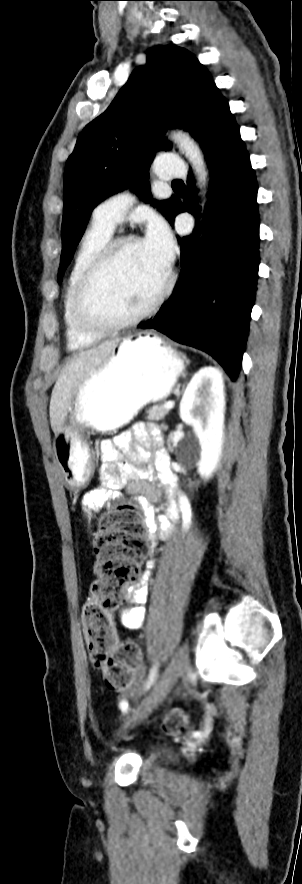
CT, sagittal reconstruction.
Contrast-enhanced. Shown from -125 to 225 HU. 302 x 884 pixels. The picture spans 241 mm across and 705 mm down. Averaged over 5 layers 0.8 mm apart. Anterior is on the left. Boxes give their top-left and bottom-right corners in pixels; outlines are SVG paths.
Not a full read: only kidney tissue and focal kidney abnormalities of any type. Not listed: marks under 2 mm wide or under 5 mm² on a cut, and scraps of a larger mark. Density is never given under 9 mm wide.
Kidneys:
Left kidney tissue: outline M204 366H215L223 377L222 384L224 389L225 400V422L223 430L222 449L218 458V462L211 474L203 479L199 471V465L201 461L200 445L191 426L185 423L180 417V402L191 379L196 372Z.
No focal abnormality is marked in the left kidney on this image.